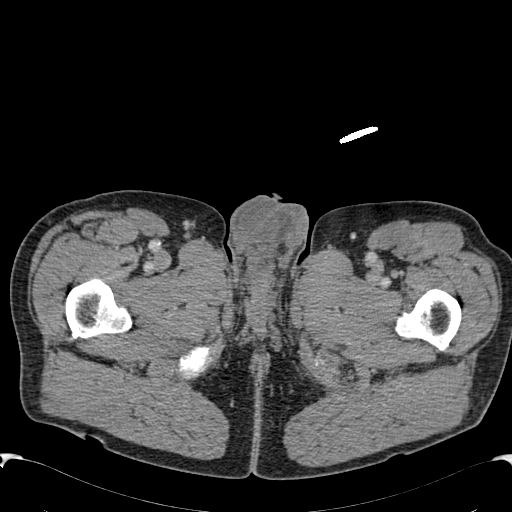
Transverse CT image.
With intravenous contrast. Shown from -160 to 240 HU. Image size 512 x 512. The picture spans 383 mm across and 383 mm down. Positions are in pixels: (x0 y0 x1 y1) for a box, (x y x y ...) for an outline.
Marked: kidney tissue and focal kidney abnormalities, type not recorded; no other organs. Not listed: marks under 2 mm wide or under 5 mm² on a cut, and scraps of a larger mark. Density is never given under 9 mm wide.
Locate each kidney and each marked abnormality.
No kidney is on this slice, which lies about 25 cm below the level of the kidneys.